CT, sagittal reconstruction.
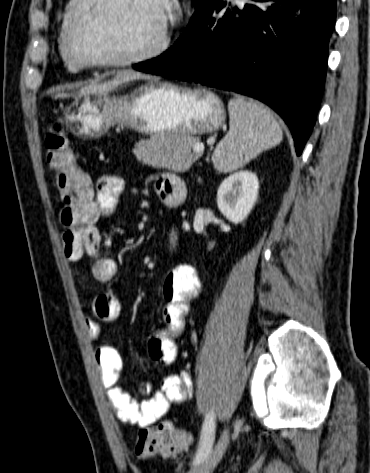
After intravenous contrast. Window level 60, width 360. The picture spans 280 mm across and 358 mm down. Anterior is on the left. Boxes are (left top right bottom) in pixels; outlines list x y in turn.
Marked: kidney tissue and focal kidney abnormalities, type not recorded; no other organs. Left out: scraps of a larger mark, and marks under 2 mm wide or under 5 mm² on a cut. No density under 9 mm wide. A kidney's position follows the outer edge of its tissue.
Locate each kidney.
The left renal parenchyma is at (215 168 261 226).
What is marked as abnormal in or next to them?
The left kidney shows no marked abnormality here.